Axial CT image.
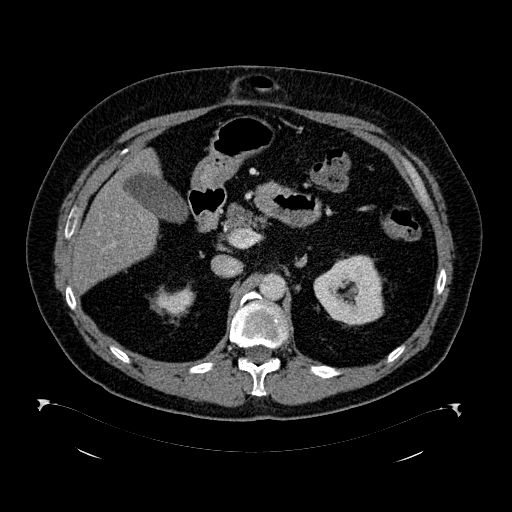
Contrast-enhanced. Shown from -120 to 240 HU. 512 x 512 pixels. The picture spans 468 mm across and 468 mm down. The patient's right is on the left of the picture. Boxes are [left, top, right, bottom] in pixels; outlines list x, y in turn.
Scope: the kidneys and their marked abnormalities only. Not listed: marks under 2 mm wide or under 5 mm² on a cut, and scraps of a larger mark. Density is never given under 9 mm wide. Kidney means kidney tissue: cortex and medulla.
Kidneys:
The right renal parenchyma is at [155, 287, 195, 315], cut through its upper pole. Left kidney tissue: [311, 252, 386, 327]; the slice crosses its upper pole.
No focal abnormality is marked in either kidney on this image.